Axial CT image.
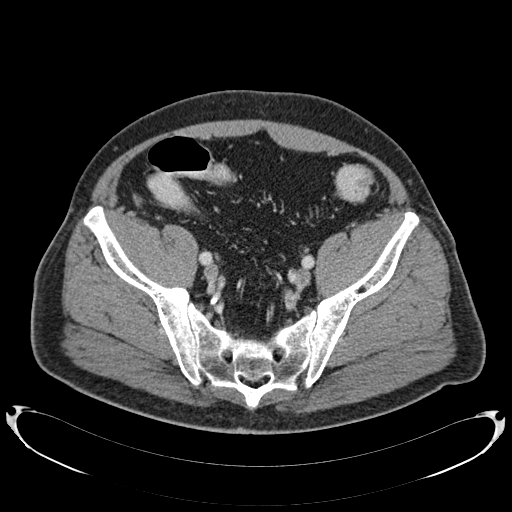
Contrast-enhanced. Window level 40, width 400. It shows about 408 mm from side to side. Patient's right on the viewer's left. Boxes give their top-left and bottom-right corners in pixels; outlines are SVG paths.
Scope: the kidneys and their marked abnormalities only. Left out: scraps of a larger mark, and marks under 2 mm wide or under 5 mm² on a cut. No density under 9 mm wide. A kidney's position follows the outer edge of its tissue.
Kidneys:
No kidney is on this slice, which lies roughly 7 cm below the level of the kidneys.